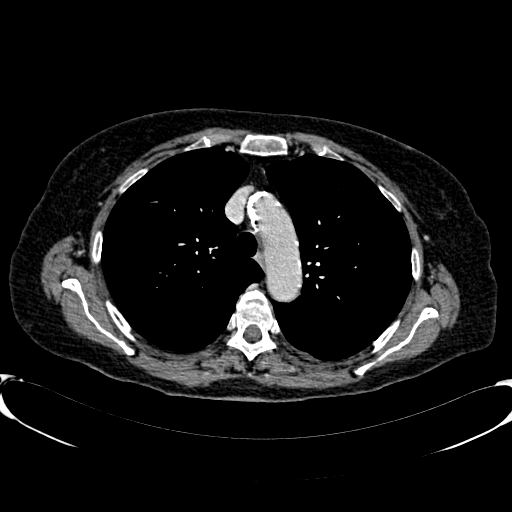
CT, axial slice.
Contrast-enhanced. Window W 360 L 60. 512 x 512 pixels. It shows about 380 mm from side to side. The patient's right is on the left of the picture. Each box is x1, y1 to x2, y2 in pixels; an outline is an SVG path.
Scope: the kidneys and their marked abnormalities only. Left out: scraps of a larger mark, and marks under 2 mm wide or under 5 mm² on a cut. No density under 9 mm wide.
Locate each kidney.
This slice is about 22 cm above the level of the kidney and shows no kidney.
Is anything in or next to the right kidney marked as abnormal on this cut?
No.
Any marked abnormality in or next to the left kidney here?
No.